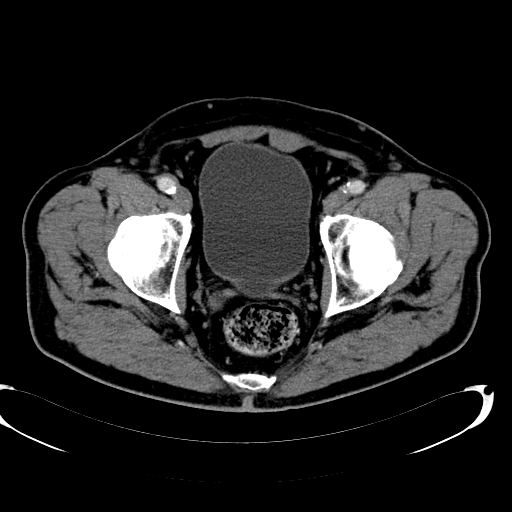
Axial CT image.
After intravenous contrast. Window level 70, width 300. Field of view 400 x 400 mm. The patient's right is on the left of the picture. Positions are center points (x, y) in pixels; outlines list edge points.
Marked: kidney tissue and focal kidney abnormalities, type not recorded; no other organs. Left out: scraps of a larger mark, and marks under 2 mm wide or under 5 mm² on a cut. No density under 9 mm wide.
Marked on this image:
This slice is about 15 cm below the level of the kidney and shows no kidney.